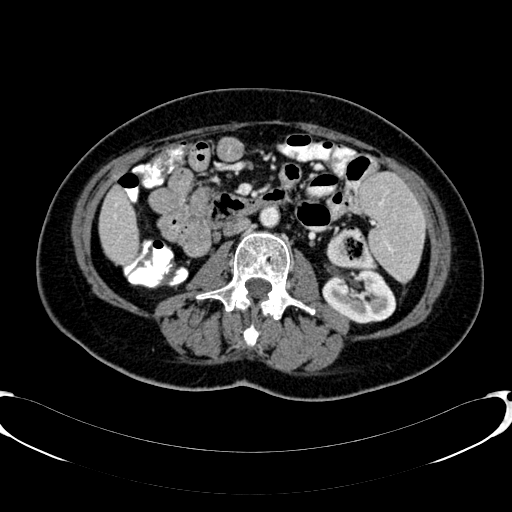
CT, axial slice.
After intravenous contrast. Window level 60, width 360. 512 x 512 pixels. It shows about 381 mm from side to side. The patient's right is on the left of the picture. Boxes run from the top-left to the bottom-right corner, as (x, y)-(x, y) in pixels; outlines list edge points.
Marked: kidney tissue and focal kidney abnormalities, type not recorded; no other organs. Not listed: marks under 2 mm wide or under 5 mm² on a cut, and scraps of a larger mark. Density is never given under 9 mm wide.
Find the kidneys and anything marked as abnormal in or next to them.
No right kidney on this image. Left kidney tissue: (321, 269)-(397, 325).
No focal abnormality is marked in the left kidney on this image.